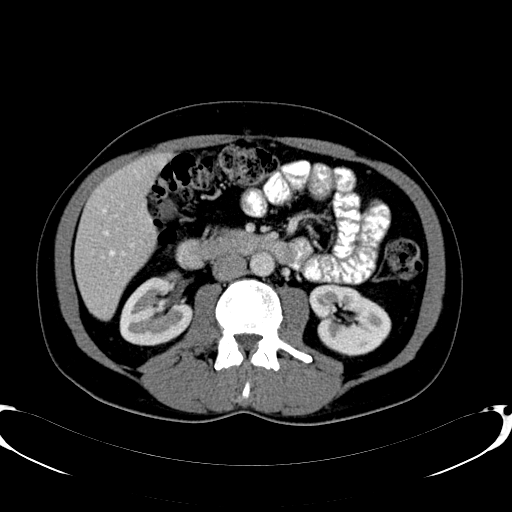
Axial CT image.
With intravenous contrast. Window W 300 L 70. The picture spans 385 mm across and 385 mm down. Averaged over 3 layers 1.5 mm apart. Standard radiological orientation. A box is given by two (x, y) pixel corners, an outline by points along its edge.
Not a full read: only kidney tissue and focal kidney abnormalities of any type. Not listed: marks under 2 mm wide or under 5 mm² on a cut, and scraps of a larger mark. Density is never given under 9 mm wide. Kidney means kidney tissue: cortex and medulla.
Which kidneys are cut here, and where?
The right renal parenchyma is at (117, 271)-(194, 347), at the level of its mid portion. Left kidney tissue: (308, 283)-(393, 356).
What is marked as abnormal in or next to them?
No focal abnormality is marked in either kidney on this image.